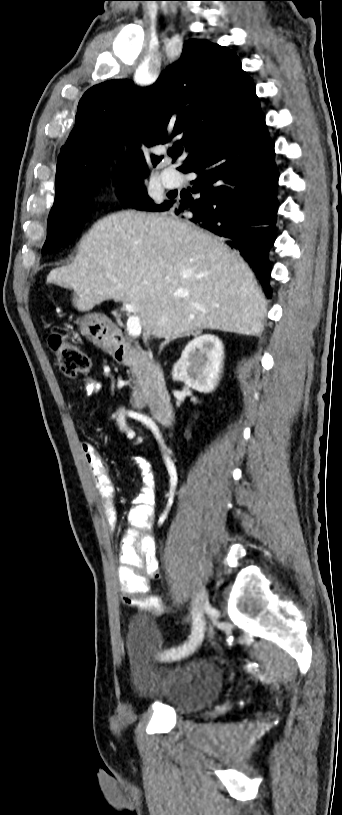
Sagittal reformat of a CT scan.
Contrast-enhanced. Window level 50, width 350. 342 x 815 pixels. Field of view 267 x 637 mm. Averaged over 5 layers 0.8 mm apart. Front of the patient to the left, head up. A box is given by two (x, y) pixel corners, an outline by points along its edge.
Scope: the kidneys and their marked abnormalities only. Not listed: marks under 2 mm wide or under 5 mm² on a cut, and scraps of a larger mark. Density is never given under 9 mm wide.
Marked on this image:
Right kidney (170, 332)-(226, 394).
No abnormality is recorded in the right kidney on this cut.